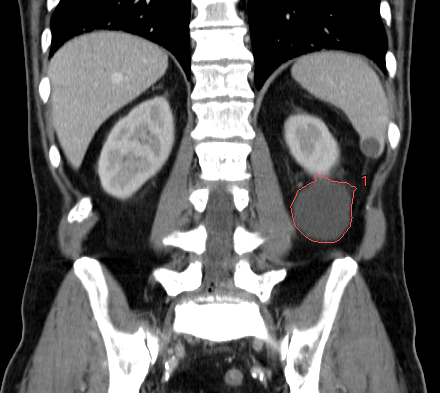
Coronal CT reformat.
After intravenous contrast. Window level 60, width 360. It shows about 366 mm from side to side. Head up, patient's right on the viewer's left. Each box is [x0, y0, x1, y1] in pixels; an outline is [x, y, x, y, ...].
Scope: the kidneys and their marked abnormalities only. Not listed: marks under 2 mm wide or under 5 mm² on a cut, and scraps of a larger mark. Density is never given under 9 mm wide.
Right kidney [95, 95, 177, 201]. Left kidney [283, 112, 341, 183].
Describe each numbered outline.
1. Focal abnormality of the left kidney, 57 by 53 mm, about 5 HU inside, near water density.